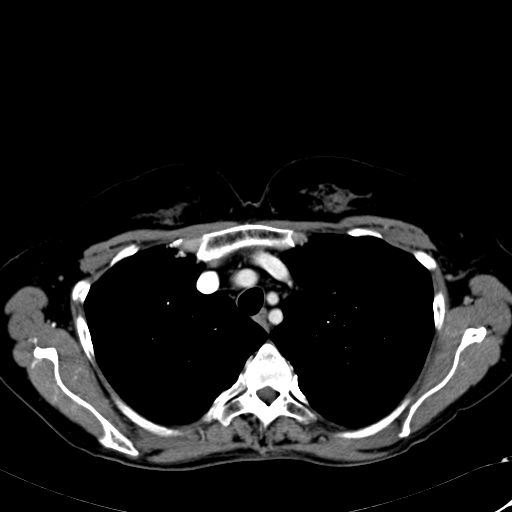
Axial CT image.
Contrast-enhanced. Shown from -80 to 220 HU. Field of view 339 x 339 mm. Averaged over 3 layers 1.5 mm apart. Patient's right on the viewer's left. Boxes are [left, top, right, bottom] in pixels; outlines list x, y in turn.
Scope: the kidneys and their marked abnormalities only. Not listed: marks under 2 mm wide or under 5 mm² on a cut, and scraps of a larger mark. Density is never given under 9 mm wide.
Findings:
No kidney is on this slice, which lies roughly 21 cm above the level of the kidney.